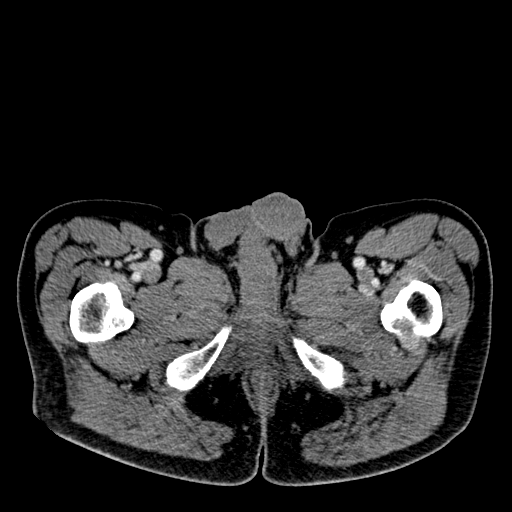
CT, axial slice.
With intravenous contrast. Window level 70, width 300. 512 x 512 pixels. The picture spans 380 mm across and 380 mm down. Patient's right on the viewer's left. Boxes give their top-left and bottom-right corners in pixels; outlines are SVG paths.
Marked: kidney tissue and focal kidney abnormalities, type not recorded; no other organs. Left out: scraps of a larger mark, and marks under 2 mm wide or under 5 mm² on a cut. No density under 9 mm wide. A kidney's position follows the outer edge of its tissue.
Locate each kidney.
No kidney is on this slice, which lies about 22 cm below the level of the kidney.
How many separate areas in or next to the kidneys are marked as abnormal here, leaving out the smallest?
None.